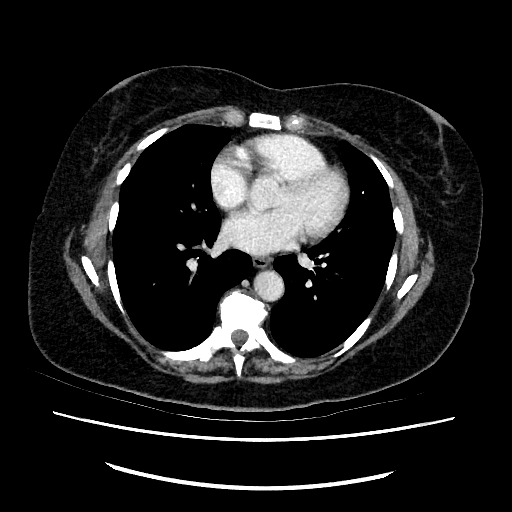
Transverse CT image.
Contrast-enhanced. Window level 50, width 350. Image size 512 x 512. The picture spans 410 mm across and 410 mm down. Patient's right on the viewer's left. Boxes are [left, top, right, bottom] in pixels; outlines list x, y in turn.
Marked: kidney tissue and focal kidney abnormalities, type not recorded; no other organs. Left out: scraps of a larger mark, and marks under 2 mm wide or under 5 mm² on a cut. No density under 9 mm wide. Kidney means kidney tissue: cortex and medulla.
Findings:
This slice is about 10 cm above the level of the kidneys and shows no kidney.